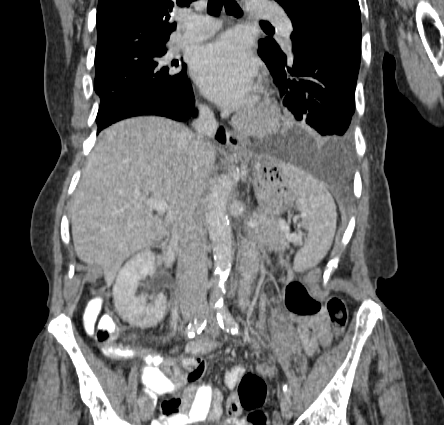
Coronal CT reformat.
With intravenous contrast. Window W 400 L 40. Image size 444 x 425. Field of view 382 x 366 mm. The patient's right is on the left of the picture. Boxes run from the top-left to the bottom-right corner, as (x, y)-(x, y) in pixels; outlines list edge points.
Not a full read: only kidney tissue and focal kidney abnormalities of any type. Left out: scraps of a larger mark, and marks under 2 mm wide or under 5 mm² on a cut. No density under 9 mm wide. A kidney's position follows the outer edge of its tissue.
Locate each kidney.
Right kidney tissue: outline (142, 251) (153, 251) (156, 270) (154, 275) (146, 275) (142, 278) (138, 287) (138, 294) (136, 296) (143, 303) (147, 305) (151, 305) (153, 303) (151, 297) (156, 296) (159, 293) (164, 294) (167, 300) (167, 307) (163, 318) (154, 327) (133, 327) (124, 319) (122, 319) (114, 310) (111, 293) (120, 269) (132, 256). No left kidney on this image.
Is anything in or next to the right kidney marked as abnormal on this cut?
No. No focal abnormality is marked in the right kidney on this image.
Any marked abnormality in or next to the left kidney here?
No.